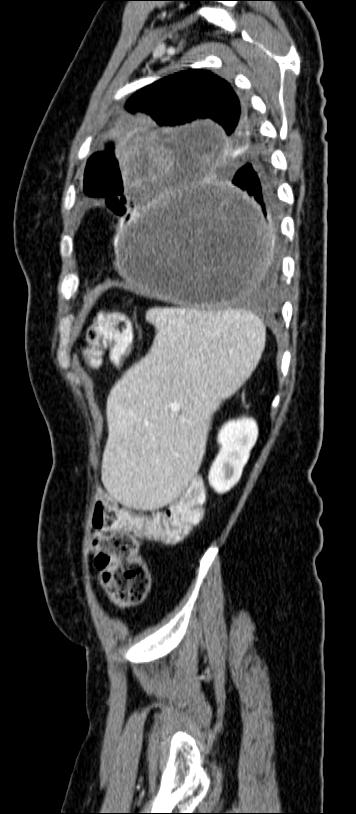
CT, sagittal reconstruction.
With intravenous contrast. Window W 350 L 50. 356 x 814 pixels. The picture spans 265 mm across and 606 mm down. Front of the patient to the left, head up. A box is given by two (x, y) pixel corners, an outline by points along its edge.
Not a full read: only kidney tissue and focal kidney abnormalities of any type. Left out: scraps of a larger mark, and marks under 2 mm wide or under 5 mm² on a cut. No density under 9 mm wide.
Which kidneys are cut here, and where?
The left renal parenchyma is at (207, 415)-(260, 496).
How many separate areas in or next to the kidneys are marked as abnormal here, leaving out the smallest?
None.
No focal lesion is recorded in the left kidney on this cut.